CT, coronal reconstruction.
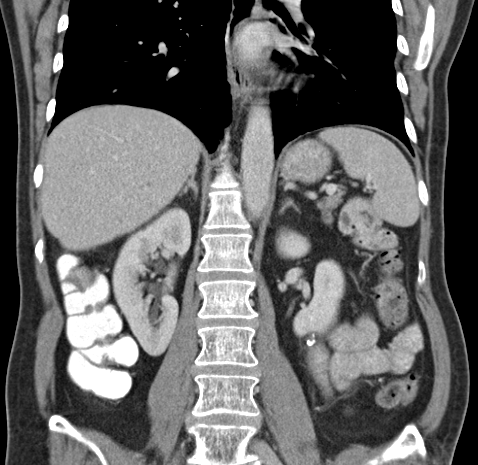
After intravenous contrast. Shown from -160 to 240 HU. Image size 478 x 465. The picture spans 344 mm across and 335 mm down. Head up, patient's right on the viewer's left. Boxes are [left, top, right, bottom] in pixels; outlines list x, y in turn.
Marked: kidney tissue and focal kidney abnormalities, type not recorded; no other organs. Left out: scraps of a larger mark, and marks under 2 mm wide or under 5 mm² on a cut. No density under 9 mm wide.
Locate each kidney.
Right kidney tissue: in two parts, outline [174, 208, 180, 208, 184, 210, 190, 219, 191, 244, 187, 252, 183, 257, 179, 257, 176, 253, 169, 251, 164, 247, 158, 247, 156, 250, 157, 258, 152, 263, 148, 264, 146, 268, 139, 273, 139, 280, 136, 284, 147, 305, 148, 313, 151, 317, 155, 318, 161, 314, 161, 298, 163, 295, 168, 293, 174, 296, 179, 306, 177, 324, 171, 336, 168, 346, 160, 355, 152, 356, 148, 354, 140, 345, 117, 304, 112, 284, 113, 271, 119, 254, 129, 239, 129, 237, 146, 227, 154, 219, 164, 214, 168, 210] and [163, 263, 178, 288]. Left kidney tissue: in two parts, outline [288, 231, 292, 231, 299, 234, 308, 241, 310, 246, 309, 252, 307, 254, 298, 258, 289, 258, 283, 256, 278, 251, 277, 236, 281, 232, 287, 232] and outline [324, 260, 332, 260, 336, 262, 344, 274, 344, 293, 339, 303, 338, 315, 333, 324, 322, 335, 312, 337, 312, 334, 309, 332, 306, 336, 301, 336, 296, 334, 294, 331, 293, 322, 296, 314, 302, 308, 306, 307, 311, 301, 313, 296, 313, 282, 316, 273, 316, 268, 320, 262].
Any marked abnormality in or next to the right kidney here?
Yes. Right renal abnormality, at [138, 238, 147, 243]; under 5 mm on this cut.
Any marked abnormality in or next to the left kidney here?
Yes. 6 mm abnormality of the left kidney, lower third, at [305, 331, 314, 339].